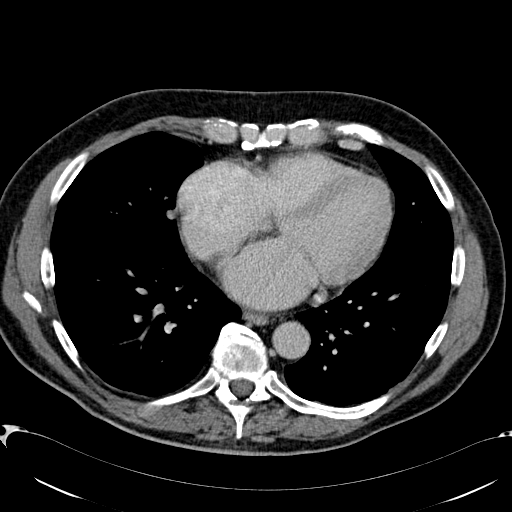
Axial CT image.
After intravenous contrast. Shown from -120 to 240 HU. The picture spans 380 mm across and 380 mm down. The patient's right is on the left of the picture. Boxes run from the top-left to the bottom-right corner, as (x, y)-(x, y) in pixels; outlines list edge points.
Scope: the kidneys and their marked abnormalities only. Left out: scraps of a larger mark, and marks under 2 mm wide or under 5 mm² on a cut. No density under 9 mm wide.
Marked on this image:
This slice is roughly 10 cm above the level of the kidney and shows no kidney.